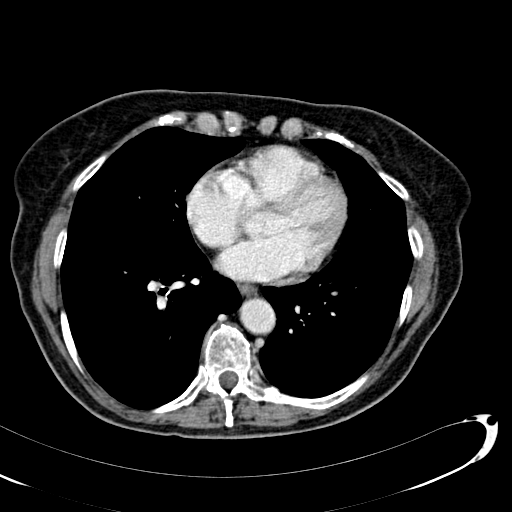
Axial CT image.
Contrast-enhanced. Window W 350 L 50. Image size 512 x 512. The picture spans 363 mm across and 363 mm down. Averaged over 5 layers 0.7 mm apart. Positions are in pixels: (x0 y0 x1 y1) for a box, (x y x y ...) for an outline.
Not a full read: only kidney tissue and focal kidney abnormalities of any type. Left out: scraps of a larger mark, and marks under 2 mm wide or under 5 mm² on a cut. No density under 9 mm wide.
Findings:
The slice lies above the level of the kidneys, by roughly 9 cm; no kidney tissue is cut.